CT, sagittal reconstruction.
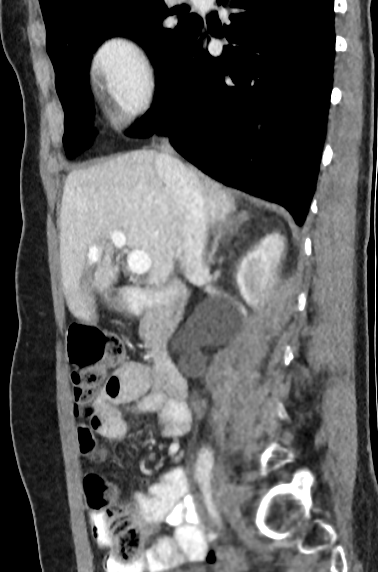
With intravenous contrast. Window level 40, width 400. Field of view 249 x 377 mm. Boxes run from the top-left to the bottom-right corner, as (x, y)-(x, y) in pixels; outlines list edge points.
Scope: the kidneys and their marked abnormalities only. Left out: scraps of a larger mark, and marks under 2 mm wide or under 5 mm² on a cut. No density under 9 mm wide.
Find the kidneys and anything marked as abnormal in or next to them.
Right kidney tissue: (236, 230)-(288, 307).
The right kidney shows no marked lesion here.